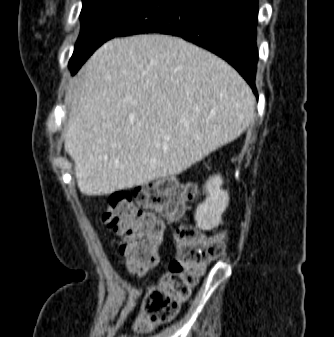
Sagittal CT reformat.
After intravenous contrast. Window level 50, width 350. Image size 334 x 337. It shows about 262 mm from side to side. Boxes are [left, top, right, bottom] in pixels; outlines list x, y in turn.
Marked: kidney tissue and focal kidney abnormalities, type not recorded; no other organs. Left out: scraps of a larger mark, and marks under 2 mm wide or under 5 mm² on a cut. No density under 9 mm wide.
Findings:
The right renal parenchyma is at [193, 173, 229, 232].
No focal abnormality is recorded in the right kidney on this cut.